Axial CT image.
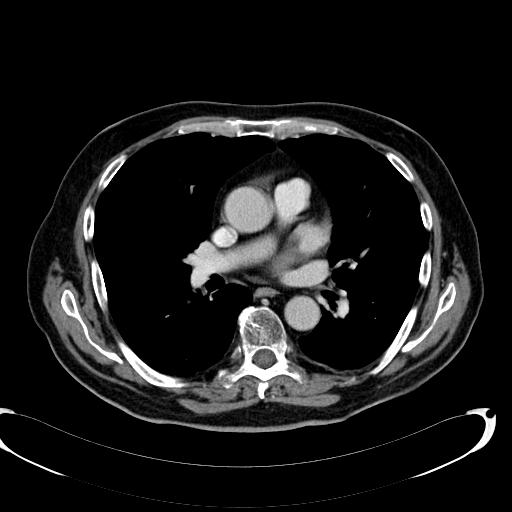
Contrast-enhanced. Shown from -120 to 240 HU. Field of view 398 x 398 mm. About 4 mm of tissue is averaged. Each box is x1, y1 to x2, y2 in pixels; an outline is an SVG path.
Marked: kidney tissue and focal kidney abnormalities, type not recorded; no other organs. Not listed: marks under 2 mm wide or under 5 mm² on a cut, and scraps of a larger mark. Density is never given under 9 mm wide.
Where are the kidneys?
The slice lies above the level of the kidneys, by about 13 cm; no kidney tissue is cut.
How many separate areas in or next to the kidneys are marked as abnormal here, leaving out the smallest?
None.